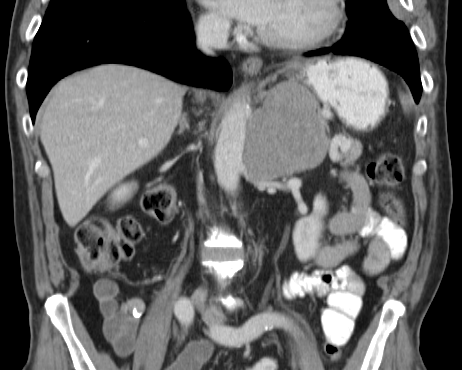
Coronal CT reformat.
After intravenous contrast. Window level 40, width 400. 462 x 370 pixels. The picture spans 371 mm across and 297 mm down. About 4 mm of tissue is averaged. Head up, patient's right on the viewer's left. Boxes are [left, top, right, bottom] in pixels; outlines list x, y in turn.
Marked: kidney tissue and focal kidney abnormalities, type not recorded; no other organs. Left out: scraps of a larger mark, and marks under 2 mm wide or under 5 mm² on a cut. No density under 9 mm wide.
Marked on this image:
Right kidney tissue: [108, 179, 138, 204]. Left kidney tissue: [291, 192, 329, 264].
No focal abnormality is marked in either kidney on this image.